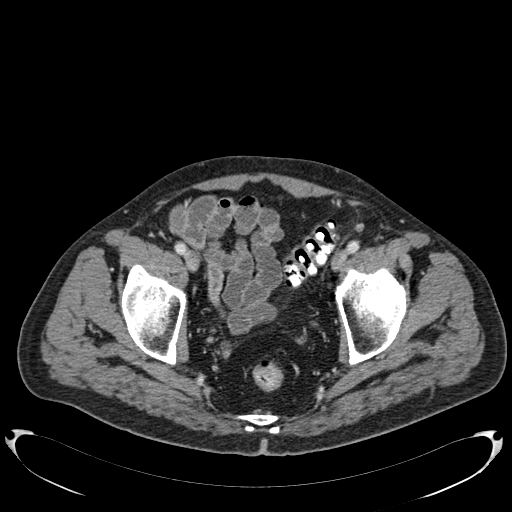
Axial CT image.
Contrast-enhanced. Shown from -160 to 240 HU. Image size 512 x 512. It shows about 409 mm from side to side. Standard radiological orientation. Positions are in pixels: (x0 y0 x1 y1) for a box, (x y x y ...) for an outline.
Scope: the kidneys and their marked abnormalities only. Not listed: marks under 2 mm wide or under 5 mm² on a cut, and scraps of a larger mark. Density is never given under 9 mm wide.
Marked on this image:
The slice lies below the level of the kidneys, by about 15 cm; no kidney tissue is cut.